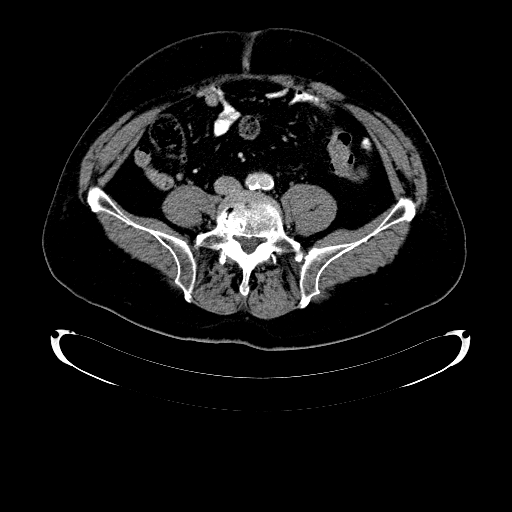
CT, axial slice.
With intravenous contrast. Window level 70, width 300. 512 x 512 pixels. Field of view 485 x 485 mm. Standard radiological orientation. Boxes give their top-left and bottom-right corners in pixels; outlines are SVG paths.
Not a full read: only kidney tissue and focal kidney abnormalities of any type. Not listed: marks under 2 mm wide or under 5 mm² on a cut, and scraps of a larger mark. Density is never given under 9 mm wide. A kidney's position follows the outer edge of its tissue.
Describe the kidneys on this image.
This slice is about 3 cm below the level of the kidneys and shows no kidney.